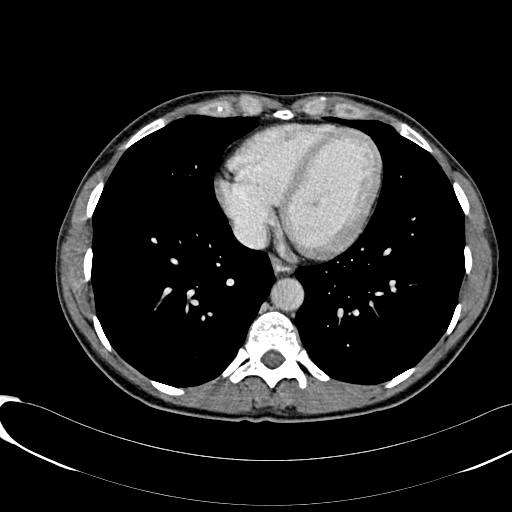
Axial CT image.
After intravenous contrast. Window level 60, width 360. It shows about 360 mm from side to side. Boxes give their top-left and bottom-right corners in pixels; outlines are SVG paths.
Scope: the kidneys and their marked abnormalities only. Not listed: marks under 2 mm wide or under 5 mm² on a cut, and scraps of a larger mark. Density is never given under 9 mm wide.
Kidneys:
This slice is roughly 5 cm above the level of the kidneys and shows no kidney.